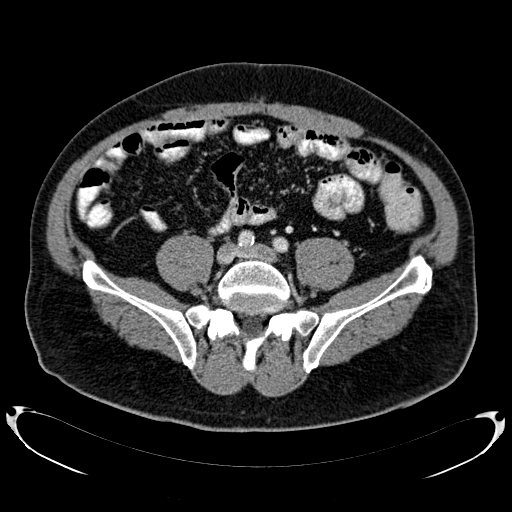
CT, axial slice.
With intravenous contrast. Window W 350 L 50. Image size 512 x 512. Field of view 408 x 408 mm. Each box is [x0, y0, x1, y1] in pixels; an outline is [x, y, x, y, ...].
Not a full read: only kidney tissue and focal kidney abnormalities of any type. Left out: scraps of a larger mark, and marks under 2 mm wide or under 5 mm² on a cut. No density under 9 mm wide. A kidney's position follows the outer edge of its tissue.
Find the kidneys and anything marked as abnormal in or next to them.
No kidney is on this slice, which lies less than 3 cm below the level of the kidneys.